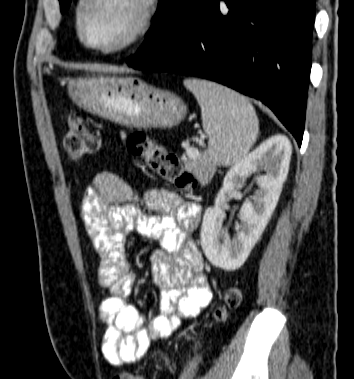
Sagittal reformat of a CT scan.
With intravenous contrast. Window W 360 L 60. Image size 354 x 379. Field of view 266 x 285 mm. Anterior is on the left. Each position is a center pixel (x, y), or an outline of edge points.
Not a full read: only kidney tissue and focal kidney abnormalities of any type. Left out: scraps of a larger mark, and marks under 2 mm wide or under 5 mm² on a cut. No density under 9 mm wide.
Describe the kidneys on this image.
Left kidney tissue: outline (277, 134) (280, 136) (286, 136) (292, 144) (290, 168) (287, 177) (284, 181) (283, 189) (280, 193) (278, 203) (275, 206) (260, 237) (247, 256) (242, 267) (235, 271) (224, 271) (209, 261) (200, 243) (200, 229) (202, 224) (202, 217) (206, 212) (208, 206) (212, 206) (217, 200) (215, 196) (222, 190) (224, 178) (233, 164) (245, 154) (250, 152) (256, 146).
The left kidney shows no marked focal lesion here.